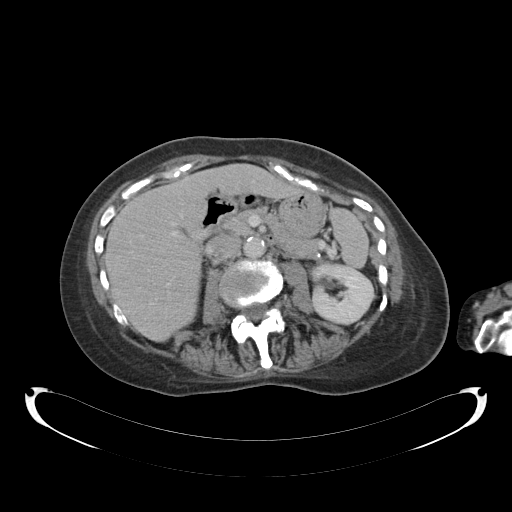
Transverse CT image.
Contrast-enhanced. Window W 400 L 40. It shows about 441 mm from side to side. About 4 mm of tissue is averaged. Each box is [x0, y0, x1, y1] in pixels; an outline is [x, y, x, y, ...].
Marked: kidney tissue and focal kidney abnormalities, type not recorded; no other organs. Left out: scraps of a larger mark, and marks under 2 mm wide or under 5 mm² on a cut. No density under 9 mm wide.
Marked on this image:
No right kidney on this image. Left kidney tissue: [310, 261, 377, 328]; the slice crosses its interpolar region.
No focal abnormality is marked in the left kidney on this image.